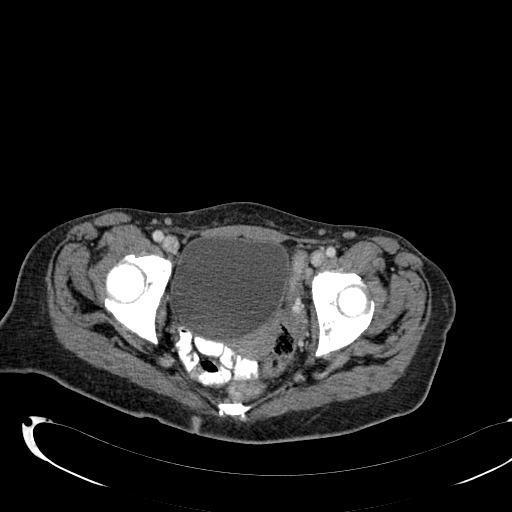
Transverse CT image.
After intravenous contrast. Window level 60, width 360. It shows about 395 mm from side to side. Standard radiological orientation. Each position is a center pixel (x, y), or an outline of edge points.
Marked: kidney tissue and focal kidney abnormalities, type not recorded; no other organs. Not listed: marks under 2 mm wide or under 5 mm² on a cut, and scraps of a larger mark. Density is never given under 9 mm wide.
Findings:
The slice lies below the level of the kidneys, by roughly 12 cm; no kidney tissue is cut.